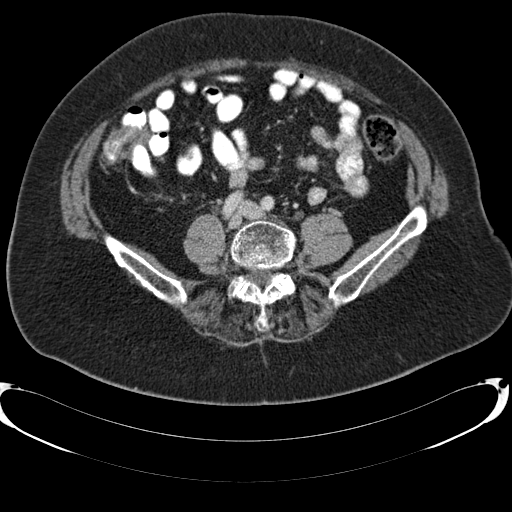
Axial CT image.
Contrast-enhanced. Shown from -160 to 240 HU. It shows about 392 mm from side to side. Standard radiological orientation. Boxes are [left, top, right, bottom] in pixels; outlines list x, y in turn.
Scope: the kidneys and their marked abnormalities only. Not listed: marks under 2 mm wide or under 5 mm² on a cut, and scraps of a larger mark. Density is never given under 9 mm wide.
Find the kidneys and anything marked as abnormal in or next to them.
No kidney is on this slice, which lies roughly 3 cm below the level of the kidneys.